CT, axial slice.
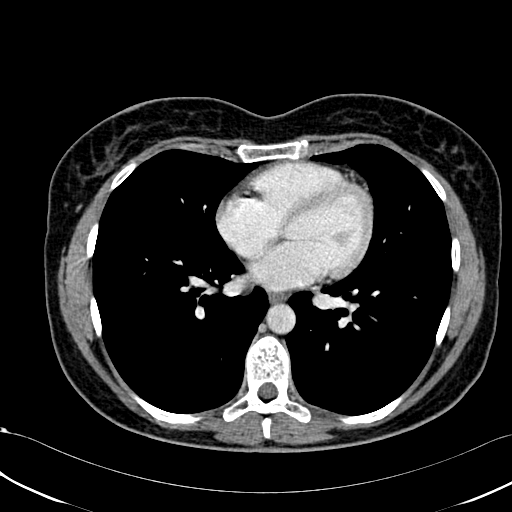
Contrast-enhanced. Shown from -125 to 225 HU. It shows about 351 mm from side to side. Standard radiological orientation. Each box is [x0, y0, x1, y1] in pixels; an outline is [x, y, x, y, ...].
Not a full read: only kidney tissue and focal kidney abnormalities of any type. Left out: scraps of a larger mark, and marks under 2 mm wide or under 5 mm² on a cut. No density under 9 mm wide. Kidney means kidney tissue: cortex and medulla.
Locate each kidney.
This slice is roughly 9 cm above the level of the kidneys and shows no kidney.
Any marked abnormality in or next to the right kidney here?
No.
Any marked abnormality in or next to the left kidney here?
No.